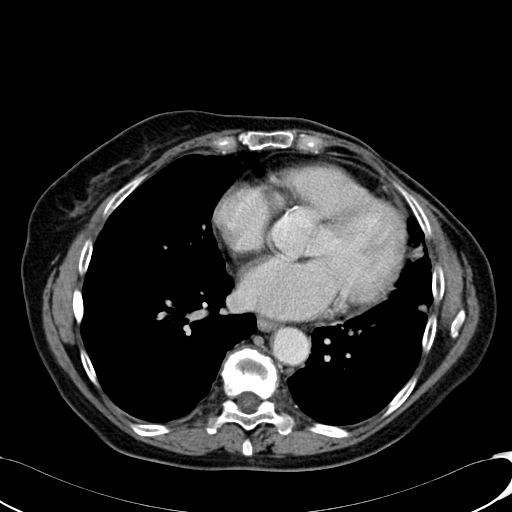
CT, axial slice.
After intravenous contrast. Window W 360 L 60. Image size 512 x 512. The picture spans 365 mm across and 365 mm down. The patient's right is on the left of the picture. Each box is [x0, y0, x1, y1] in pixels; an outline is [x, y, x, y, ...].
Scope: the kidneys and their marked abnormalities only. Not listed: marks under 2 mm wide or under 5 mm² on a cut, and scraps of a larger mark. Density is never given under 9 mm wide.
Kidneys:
This slice is roughly 7 cm above the level of the kidneys and shows no kidney.